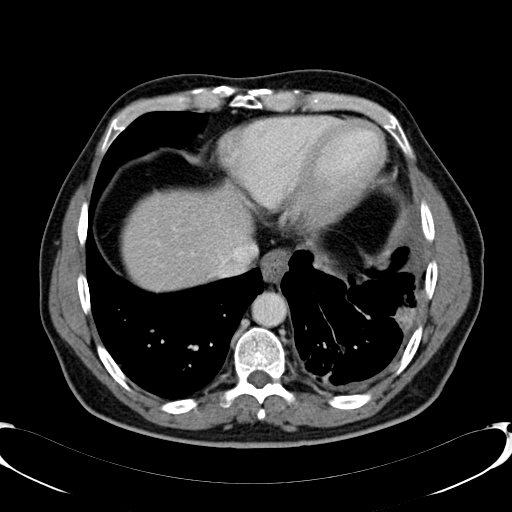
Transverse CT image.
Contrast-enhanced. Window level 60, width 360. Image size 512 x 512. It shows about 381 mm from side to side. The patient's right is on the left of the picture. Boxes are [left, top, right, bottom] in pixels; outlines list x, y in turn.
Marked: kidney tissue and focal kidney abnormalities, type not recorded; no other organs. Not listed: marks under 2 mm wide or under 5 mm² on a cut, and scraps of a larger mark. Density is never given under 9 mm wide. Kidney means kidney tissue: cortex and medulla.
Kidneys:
This slice is roughly 8 cm above the level of the kidneys and shows no kidney.